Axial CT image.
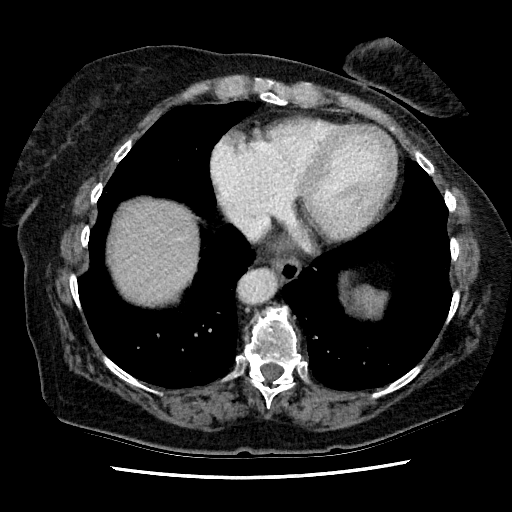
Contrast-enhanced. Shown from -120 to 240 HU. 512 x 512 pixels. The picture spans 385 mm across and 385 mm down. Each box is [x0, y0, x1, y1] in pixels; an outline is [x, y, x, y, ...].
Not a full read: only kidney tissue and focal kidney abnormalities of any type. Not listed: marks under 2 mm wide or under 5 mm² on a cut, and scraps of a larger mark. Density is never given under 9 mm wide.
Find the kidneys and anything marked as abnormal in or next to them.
This slice is less than 3 cm above the level of the kidneys and shows no kidney.